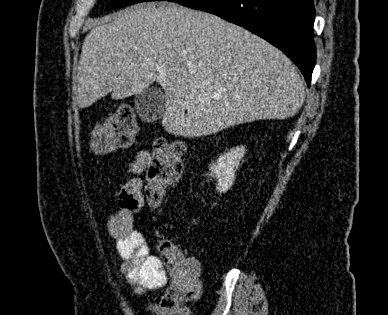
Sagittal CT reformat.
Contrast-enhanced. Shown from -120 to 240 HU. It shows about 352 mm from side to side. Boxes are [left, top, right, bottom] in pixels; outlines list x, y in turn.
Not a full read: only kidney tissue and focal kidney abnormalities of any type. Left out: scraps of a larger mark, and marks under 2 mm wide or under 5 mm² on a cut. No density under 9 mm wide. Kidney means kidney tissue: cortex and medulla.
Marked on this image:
Right kidney tissue: outline [238, 148, 246, 149, 246, 151, 243, 153, 240, 167, 233, 177, 232, 185, 225, 192, 218, 192, 216, 189, 215, 181, 211, 175, 210, 165, 217, 158, 219, 154, 226, 154, 232, 149].
No abnormality is recorded in the right kidney on this cut.